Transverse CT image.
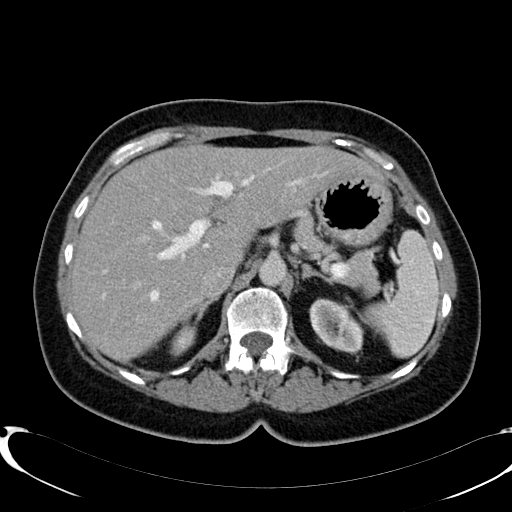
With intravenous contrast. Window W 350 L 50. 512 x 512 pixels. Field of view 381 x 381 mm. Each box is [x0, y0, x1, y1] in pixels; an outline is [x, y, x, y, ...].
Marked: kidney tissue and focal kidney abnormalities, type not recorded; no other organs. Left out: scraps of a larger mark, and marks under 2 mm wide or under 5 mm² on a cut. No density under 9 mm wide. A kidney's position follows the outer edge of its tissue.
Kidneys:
Right kidney tissue: outline [187, 328, 195, 328, 194, 343, 190, 345, 184, 352, 180, 353, 179, 355, 175, 355, 172, 352, 173, 340, 176, 338, 177, 335, 180, 332, 182, 332, 184, 329]; the slice crosses its upper pole. Left kidney tissue: outline [317, 300, 333, 301, 337, 304, 343, 305, 348, 310, 349, 315, 355, 320, 355, 322, 359, 325, 361, 329, 361, 336, 363, 337, 363, 341, 361, 342, 361, 348, 359, 351, 355, 353, 340, 351, 339, 349, 329, 347, 318, 337, 317, 334, 314, 332, 312, 322, 310, 321, 310, 306], at the level of its upper pole.
No focal abnormality is marked in either kidney on this image.